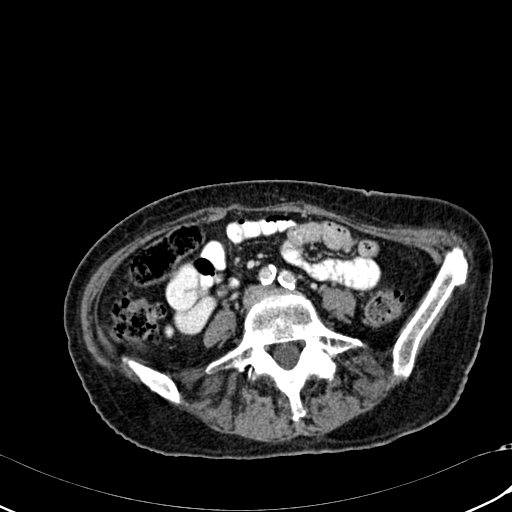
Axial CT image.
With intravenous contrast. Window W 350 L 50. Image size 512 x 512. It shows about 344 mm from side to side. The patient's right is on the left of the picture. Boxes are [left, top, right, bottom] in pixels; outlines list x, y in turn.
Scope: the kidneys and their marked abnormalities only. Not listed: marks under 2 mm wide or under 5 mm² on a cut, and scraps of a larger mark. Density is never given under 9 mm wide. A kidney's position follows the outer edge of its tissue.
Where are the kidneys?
The slice lies below the level of the kidneys, by about 3 cm; no kidney tissue is cut.
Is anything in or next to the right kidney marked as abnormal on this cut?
No.
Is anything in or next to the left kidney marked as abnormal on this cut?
No.